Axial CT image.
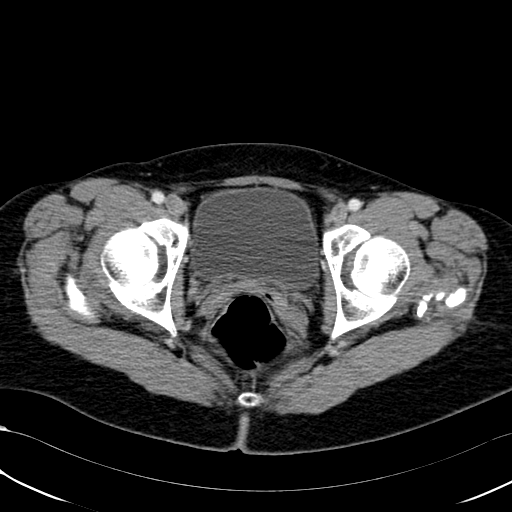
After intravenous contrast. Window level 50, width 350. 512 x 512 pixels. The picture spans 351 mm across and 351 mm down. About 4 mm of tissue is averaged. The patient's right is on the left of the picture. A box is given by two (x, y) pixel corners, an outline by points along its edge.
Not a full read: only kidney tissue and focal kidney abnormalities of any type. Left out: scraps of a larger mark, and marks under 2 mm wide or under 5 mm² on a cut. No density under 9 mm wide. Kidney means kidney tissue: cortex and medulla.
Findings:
The slice lies below the level of the kidneys, by about 17 cm; no kidney tissue is cut.